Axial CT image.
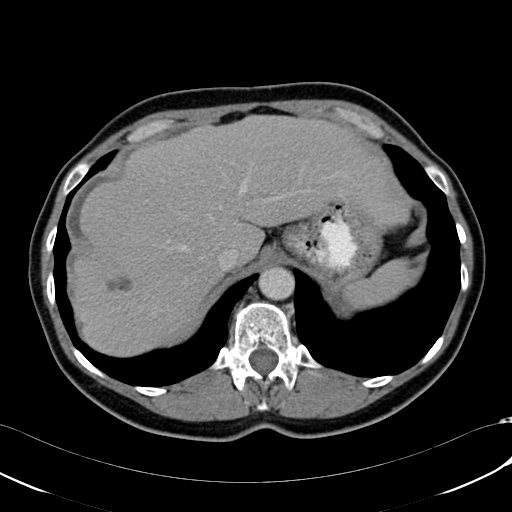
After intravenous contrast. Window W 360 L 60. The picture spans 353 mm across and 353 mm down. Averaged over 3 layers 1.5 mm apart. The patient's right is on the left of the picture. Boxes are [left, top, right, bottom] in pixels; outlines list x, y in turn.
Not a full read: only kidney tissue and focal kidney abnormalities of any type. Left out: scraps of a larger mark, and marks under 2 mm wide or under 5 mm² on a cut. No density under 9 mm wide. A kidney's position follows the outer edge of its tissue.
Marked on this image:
No kidney is on this slice, which lies less than 3 cm above the level of the kidneys.